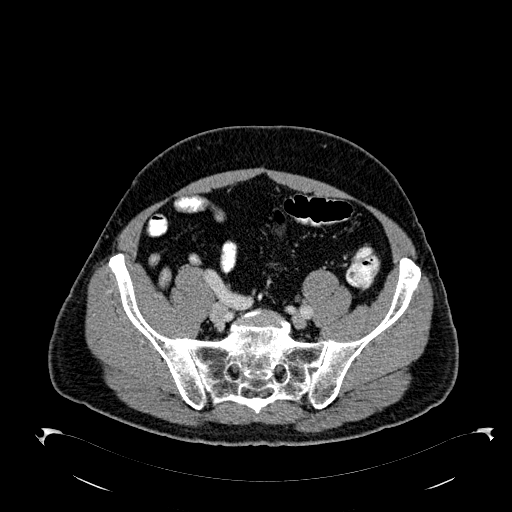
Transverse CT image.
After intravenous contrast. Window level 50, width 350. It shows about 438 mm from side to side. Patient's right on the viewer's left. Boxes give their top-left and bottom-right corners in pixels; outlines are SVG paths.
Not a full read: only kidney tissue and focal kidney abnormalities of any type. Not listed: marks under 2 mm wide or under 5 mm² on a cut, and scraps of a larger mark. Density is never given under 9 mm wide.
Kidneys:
No kidney is on this slice, which lies about 7 cm below the level of the kidneys.